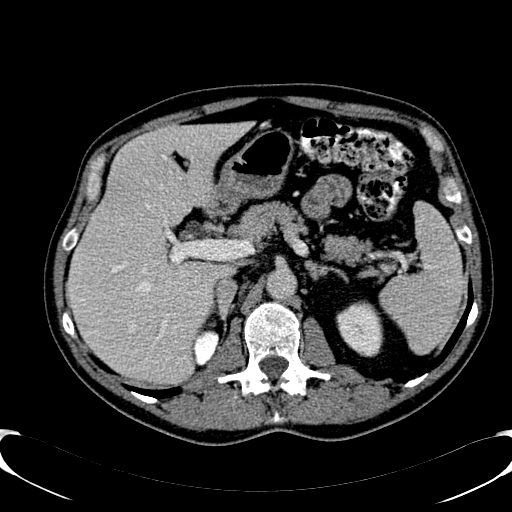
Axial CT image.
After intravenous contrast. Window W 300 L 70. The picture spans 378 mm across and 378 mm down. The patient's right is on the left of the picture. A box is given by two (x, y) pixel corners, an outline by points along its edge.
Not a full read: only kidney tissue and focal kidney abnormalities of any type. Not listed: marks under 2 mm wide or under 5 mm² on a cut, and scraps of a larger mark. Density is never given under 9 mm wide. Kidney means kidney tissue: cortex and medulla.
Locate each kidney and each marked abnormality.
The right kidney is not seen on this cut. Left kidney tissue: (336, 304)-(382, 357); the slice crosses its upper third.
The left kidney shows no marked abnormality here.